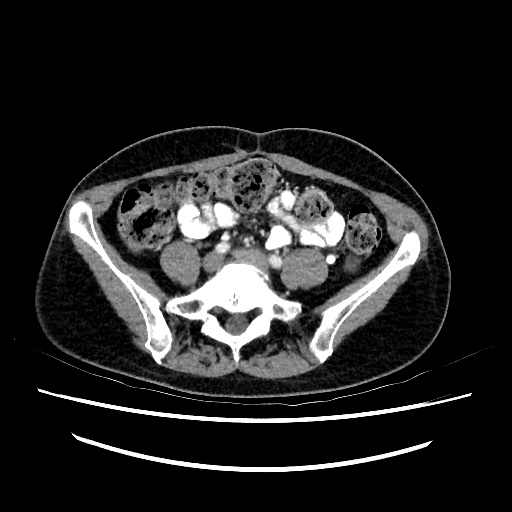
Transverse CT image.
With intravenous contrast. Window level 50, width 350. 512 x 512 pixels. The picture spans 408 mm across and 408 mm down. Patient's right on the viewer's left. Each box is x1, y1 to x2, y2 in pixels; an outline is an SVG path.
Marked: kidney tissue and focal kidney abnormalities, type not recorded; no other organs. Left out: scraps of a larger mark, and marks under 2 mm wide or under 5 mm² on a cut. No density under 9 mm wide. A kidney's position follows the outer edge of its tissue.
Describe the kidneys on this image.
No kidney is on this slice, which lies about 6 cm below the level of the kidneys.